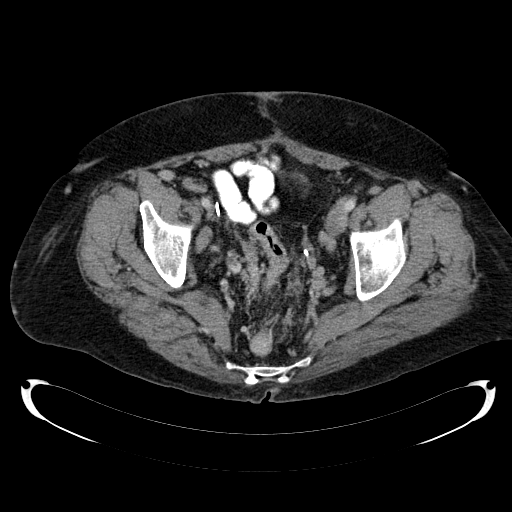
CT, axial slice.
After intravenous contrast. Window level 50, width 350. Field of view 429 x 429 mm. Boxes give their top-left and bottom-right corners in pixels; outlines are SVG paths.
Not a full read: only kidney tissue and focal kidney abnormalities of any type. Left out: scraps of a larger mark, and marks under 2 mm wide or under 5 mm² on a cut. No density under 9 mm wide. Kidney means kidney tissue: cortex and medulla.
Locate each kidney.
No kidney is on this slice, which lies roughly 13 cm below the level of the kidney.
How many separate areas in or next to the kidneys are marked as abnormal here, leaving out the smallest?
None.